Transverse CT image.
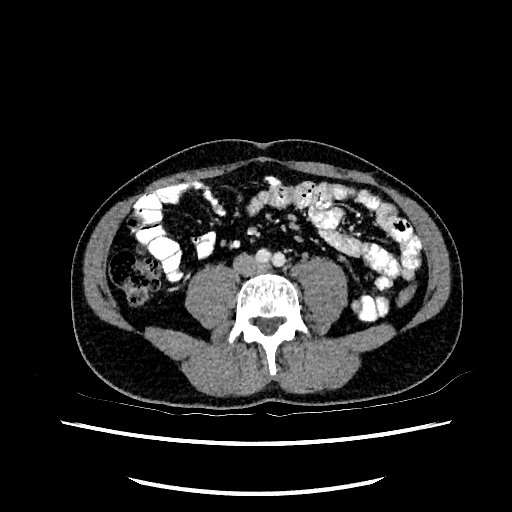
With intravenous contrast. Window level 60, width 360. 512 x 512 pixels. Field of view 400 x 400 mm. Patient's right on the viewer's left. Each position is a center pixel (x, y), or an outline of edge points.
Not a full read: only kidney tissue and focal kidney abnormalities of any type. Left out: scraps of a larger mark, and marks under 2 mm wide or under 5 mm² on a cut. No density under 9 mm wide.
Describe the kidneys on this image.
This slice is less than 3 cm below the level of the kidneys and shows no kidney.